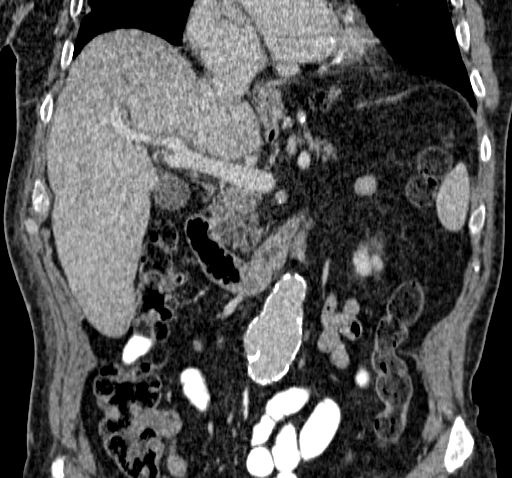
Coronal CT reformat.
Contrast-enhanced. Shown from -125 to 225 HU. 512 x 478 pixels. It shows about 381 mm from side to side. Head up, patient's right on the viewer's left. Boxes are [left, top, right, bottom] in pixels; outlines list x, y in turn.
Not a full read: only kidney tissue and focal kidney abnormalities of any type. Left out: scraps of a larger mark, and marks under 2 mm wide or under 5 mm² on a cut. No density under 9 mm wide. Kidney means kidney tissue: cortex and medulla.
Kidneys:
No right kidney on this image. The left renal parenchyma is at [351, 246, 385, 278].
No focal abnormality is marked in the left kidney on this image.